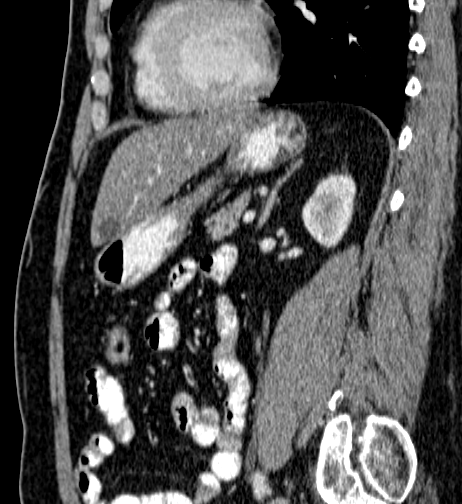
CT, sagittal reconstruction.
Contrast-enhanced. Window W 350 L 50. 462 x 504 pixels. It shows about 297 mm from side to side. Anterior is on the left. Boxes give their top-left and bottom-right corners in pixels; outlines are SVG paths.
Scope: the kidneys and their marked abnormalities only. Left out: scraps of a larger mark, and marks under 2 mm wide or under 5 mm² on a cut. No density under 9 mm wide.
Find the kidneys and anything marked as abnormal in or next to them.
Left kidney x1=301 y1=171 x2=355 y2=249.
No abnormality is recorded in the left kidney on this cut.